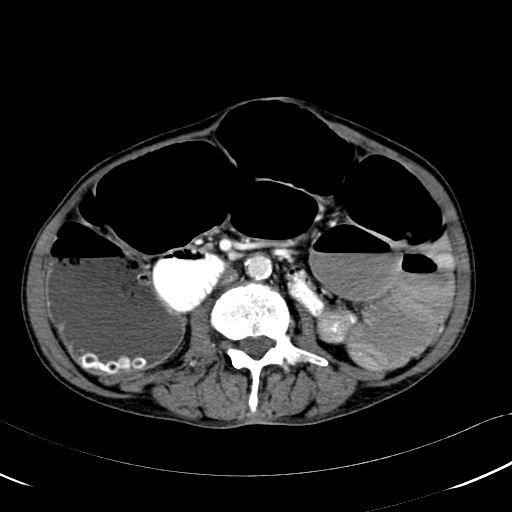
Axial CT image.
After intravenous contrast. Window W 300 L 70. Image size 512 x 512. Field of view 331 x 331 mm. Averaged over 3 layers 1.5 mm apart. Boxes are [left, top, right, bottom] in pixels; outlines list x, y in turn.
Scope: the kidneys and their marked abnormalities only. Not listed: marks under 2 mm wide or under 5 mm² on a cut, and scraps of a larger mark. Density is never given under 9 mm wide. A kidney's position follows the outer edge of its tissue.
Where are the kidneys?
This slice is less than 3 cm below the level of the kidneys and shows no kidney.
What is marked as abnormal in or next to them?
None.